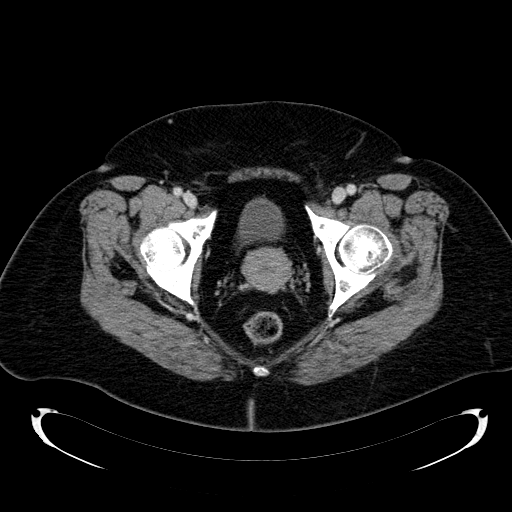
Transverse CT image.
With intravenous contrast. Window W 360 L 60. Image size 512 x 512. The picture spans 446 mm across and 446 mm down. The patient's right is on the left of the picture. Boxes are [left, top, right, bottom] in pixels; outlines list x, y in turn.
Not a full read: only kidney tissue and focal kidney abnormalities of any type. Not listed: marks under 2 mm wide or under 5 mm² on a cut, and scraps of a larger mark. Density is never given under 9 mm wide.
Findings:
No kidney is on this slice, which lies about 15 cm below the level of the kidneys.